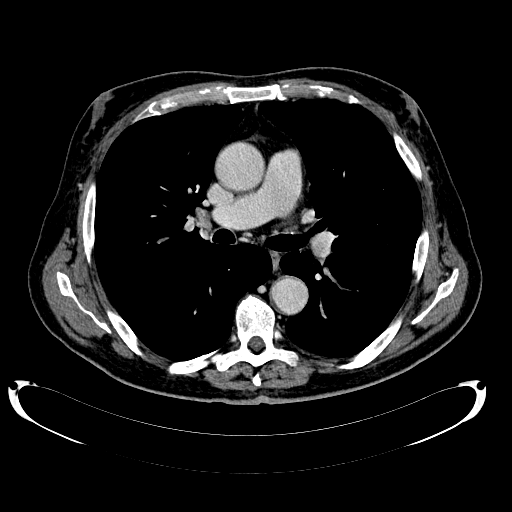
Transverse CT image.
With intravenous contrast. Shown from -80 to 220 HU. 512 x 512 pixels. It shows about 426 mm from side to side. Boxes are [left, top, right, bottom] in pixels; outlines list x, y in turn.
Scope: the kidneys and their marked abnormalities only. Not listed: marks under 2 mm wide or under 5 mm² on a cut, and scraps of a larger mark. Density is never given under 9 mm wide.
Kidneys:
This slice is about 14 cm above the level of the kidneys and shows no kidney.